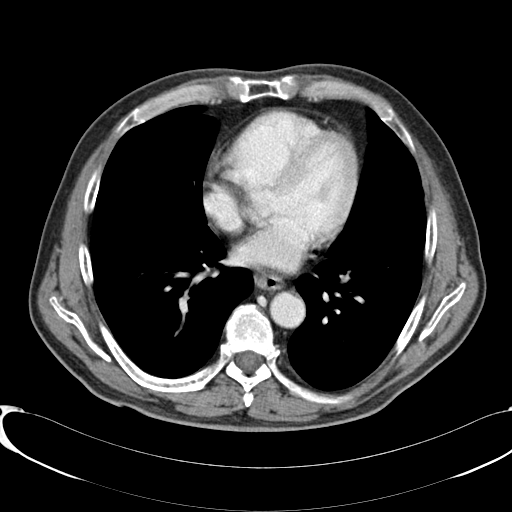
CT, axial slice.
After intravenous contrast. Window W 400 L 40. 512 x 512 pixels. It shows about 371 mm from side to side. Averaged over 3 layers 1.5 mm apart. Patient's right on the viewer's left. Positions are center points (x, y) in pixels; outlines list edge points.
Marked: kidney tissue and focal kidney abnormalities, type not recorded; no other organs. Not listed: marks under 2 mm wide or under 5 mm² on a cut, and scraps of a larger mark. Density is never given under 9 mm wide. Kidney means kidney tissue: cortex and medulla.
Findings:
No kidney is on this slice, which lies about 10 cm above the level of the kidneys.